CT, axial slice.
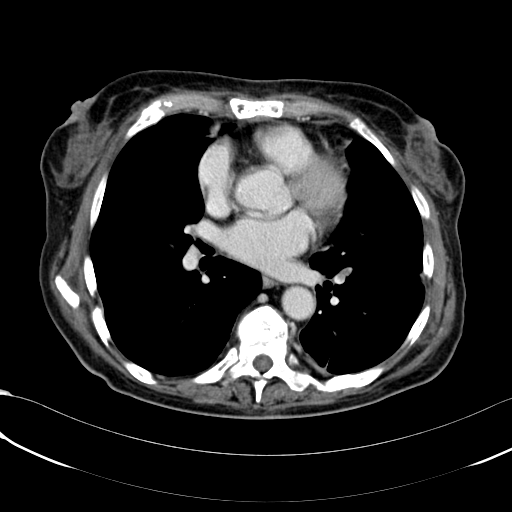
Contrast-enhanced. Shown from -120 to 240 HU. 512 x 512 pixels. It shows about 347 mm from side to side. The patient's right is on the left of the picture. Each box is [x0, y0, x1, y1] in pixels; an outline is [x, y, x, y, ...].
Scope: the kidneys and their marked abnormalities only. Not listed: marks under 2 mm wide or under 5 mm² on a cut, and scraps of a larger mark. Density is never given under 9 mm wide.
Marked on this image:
This slice is roughly 8 cm above the level of the kidneys and shows no kidney.